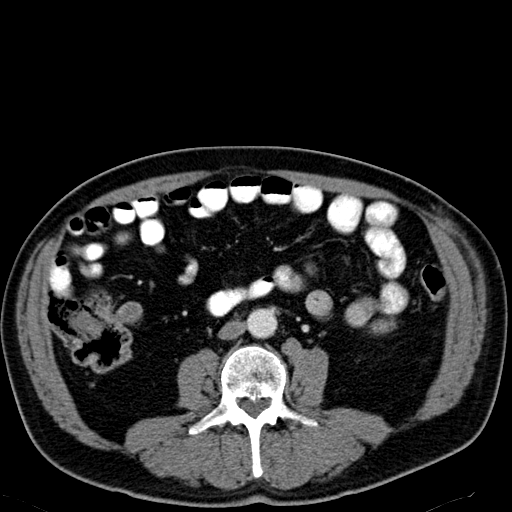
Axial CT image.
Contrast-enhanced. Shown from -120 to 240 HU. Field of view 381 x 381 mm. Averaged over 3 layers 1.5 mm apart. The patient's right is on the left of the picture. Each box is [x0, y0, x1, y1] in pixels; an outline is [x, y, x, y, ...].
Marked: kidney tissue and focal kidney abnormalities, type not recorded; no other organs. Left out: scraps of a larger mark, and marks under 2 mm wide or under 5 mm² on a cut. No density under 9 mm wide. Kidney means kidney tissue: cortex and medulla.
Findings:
The slice lies below the level of the kidneys, by less than 3 cm; no kidney tissue is cut.